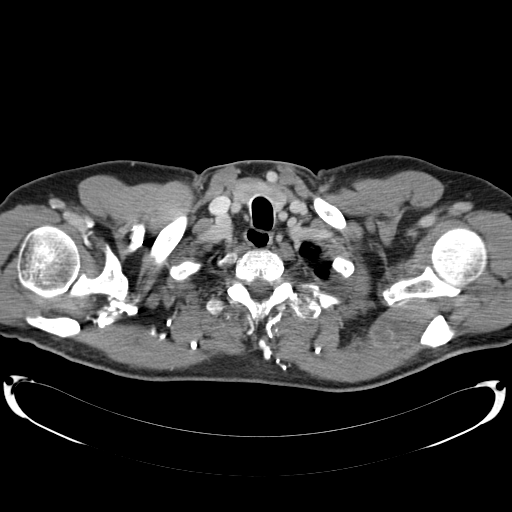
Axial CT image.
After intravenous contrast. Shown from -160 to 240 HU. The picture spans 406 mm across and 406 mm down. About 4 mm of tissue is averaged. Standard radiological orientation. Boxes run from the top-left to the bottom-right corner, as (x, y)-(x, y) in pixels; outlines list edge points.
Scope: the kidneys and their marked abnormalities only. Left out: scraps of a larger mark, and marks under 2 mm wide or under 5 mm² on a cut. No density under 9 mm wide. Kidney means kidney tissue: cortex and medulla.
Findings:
No kidney is on this slice, which lies about 29 cm above the level of the kidneys.